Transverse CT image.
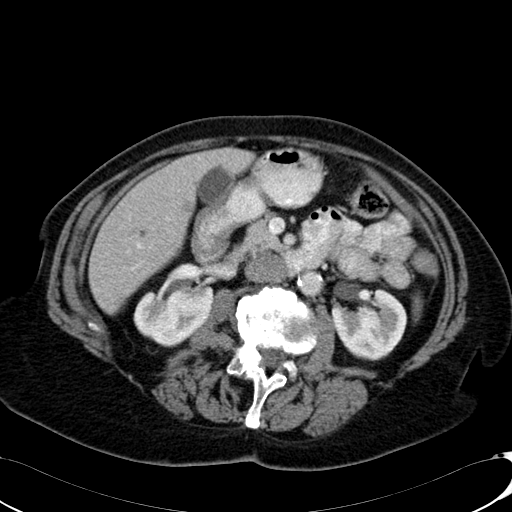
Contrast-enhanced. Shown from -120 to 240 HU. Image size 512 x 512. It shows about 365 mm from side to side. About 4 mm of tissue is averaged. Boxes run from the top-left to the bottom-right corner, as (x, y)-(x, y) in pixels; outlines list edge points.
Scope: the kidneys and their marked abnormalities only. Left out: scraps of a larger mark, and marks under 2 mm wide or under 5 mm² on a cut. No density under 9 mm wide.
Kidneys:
The right renal parenchyma is at (132, 285)-(215, 348), cut through its middle third. Left kidney tissue: (330, 288)-(409, 363), at the level of its middle third.
No focal abnormality is marked in the left kidney on this image.